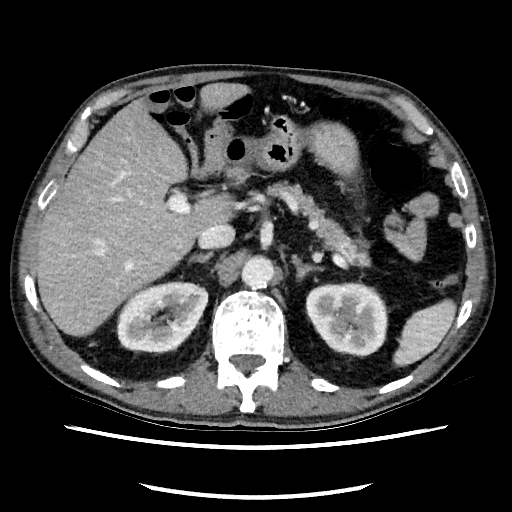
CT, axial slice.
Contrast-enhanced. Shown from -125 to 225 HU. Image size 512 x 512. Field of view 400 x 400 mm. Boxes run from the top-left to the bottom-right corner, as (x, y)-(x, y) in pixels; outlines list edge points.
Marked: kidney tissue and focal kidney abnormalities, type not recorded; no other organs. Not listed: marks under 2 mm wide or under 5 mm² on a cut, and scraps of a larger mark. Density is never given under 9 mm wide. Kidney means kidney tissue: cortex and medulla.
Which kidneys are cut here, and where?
Right kidney tissue: (116, 281)-(211, 354), cut through its upper pole. Left kidney tissue: (305, 282)-(389, 358); the slice crosses its upper pole.
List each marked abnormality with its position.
No lesion is recorded in either kidney on this cut.